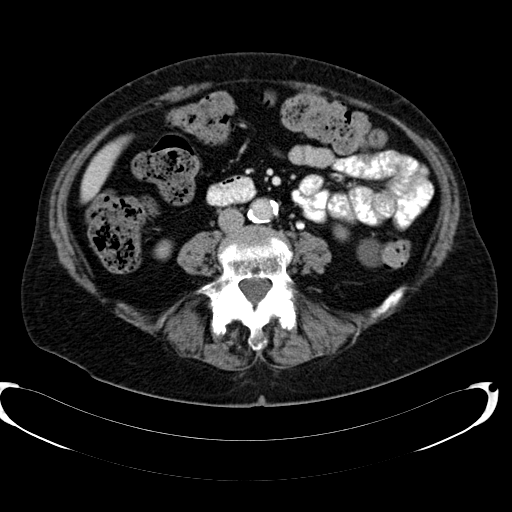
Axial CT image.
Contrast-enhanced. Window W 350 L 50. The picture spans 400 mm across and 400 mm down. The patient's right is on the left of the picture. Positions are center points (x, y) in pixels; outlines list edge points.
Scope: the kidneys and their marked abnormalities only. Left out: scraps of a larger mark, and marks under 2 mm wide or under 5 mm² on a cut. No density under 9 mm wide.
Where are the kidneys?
Right kidney tissue: outline (163, 241) (169, 241) (172, 244) (172, 248) (170, 249) (170, 253) (168, 256) (160, 257) (157, 255) (156, 248); the slice crosses its lower third. Left kidney center (341, 234).
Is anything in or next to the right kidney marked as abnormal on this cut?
No. No lesion is recorded in the right kidney on this cut.
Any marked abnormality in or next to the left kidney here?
Yes. 22 x 20 mm lesion of the left kidney, at center (368, 252); about 10 HU inside, close to water in density.